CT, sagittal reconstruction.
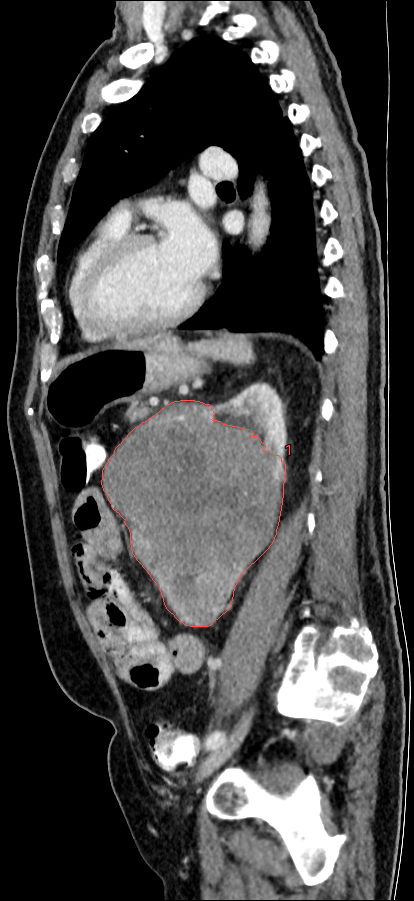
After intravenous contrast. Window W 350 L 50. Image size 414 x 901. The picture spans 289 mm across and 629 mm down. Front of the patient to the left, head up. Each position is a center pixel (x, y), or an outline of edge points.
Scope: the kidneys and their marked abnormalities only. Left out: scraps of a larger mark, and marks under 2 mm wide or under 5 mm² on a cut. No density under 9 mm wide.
Left kidney tissue: outline (259, 382) (269, 384) (278, 394) (283, 404) (286, 428) (286, 449) (284, 463) (279, 462) (279, 458) (263, 453) (261, 450) (264, 447) (264, 446) (260, 443) (258, 439) (251, 438) (250, 437) (252, 434) (250, 432) (226, 427) (219, 423) (212, 422) (210, 420) (213, 414) (210, 410) (210, 407) (206, 405) (207, 403) (218, 404) (225, 402) (246, 389) (250, 385).
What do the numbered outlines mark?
1. Abnormality of the left kidney, 156 x 127 mm, average density 55 HU.